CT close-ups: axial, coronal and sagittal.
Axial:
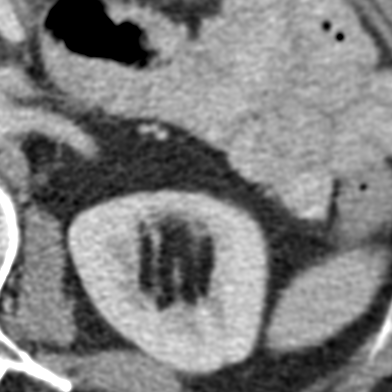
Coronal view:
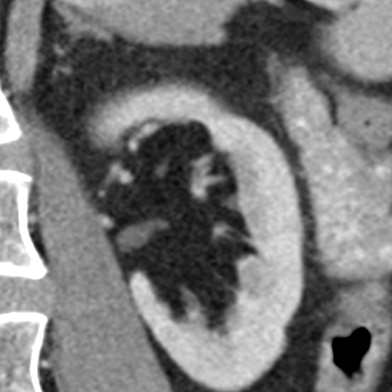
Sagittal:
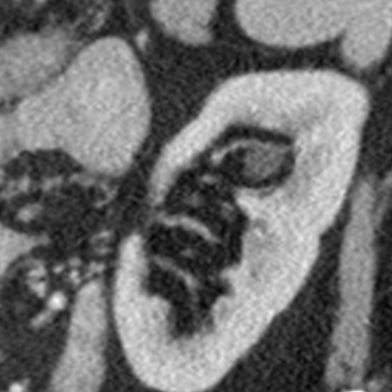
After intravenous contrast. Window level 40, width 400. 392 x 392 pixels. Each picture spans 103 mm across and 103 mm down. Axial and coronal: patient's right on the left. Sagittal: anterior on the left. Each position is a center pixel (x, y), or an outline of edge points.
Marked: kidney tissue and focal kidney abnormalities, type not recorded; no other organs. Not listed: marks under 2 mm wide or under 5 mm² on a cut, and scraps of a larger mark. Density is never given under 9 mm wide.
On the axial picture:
Left kidney tissue: outline (135, 194) (192, 194) (213, 197) (218, 202) (238, 207) (241, 212) (254, 220) (260, 231) (260, 236) (265, 242) (265, 296) (264, 306) (260, 310) (254, 346) (244, 358) (230, 360) (227, 365) (211, 371) (187, 372) (170, 368) (148, 355) (144, 349) (136, 346) (135, 342) (125, 335) (119, 334) (96, 311) (92, 297) (84, 289) (78, 263) (73, 260) (73, 253) (70, 249) (70, 228) (73, 220) (90, 208) (115, 202) (119, 197), at the level of its upper pole.
No abnormality is recorded in the left kidney on this cut.
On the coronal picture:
Left kidney tissue: outline (171, 86) (198, 93) (226, 111) (244, 117) (265, 132) (277, 145) (287, 162) (299, 198) (302, 225) (302, 284) (298, 308) (292, 317) (284, 345) (278, 356) (256, 381) (233, 391) (217, 391) (196, 381) (170, 355) (167, 348) (151, 330) (135, 295) (135, 284) (138, 280) (146, 281) (158, 295) (169, 303) (171, 314) (179, 320) (194, 323) (207, 329) (217, 329) (223, 325) (231, 309) (230, 297) (239, 287) (241, 270) (252, 245) (247, 222) (239, 205) (238, 180) (233, 165) (225, 152) (214, 141) (211, 131) (196, 119) (149, 121) (127, 129) (115, 140) (106, 140) (101, 134) (101, 117) (116, 101) (134, 92).
The left kidney shows no marked abnormality here.
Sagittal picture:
Left kidney tissue: outline (307, 68) (344, 76) (360, 86) (367, 95) (367, 114) (360, 132) (354, 179) (345, 201) (333, 222) (326, 228) (303, 283) (267, 329) (231, 366) (223, 379) (204, 391) (159, 391) (154, 390) (141, 382) (132, 370) (126, 351) (121, 344) (117, 327) (115, 290) (120, 269) (120, 254) (124, 244) (133, 239) (142, 242) (138, 256) (140, 282) (150, 294) (163, 298) (169, 303) (165, 314) (170, 331) (176, 337) (184, 337) (202, 328) (211, 321) (214, 301) (226, 290) (230, 269) (239, 256) (242, 242) (249, 228) (249, 216) (242, 205) (242, 199) (251, 193) (268, 192) (279, 186) (289, 176) (294, 163) (294, 138) (286, 129) (271, 128) (252, 120) (234, 121) (213, 142) (206, 145) (192, 161) (176, 170) (167, 181) (160, 184) (158, 172) (164, 153) (167, 147) (202, 112) (207, 100) (224, 82) (249, 72) (297, 71).
No abnormality is recorded in the left kidney on this cut.